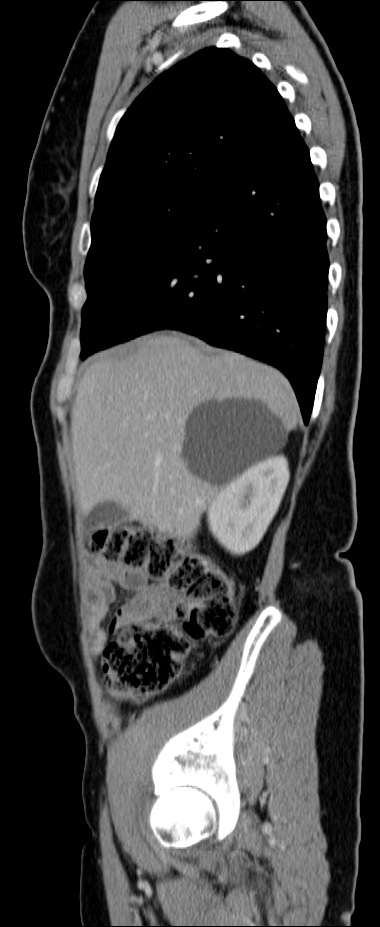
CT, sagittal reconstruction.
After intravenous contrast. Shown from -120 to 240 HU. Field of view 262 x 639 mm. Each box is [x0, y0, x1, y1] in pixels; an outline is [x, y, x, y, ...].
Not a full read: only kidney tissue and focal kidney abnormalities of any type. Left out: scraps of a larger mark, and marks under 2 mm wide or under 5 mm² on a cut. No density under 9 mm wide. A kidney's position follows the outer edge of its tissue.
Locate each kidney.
Right kidney tissue: [206, 454, 291, 555].
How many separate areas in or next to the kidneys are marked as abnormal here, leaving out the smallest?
None.
No abnormality is recorded in the right kidney on this cut.